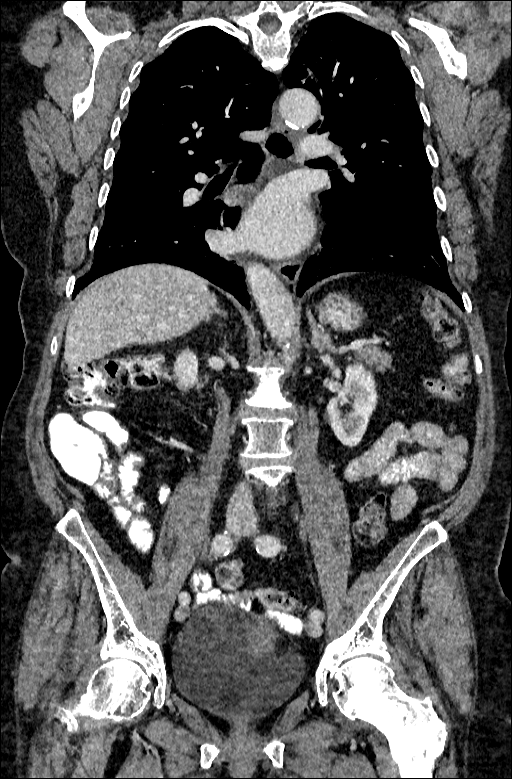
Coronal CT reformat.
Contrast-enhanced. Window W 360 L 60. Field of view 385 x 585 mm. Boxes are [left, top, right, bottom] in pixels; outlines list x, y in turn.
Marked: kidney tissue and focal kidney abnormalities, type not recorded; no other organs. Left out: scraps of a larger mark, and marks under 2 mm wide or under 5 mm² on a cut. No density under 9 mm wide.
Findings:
Right kidney [171, 351, 200, 392]. Left kidney tissue: [325, 364, 379, 448].
No lesion is recorded in either kidney on this cut.